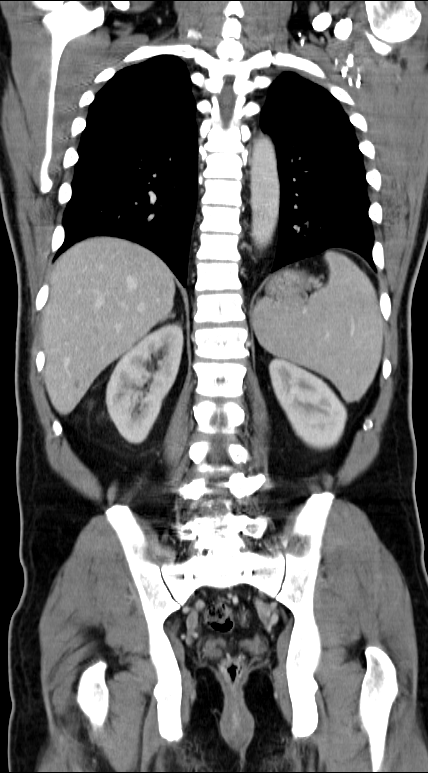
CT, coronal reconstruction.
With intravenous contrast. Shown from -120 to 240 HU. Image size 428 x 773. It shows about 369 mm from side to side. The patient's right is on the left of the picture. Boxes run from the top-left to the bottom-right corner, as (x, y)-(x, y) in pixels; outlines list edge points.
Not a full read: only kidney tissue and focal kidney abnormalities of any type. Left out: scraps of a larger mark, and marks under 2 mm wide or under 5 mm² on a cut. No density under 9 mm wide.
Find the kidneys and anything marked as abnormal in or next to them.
Right kidney tissue: (105, 323)-(185, 446). The left renal parenchyma is at (268, 357)-(349, 451).
No lesion is recorded in the left kidney on this cut.